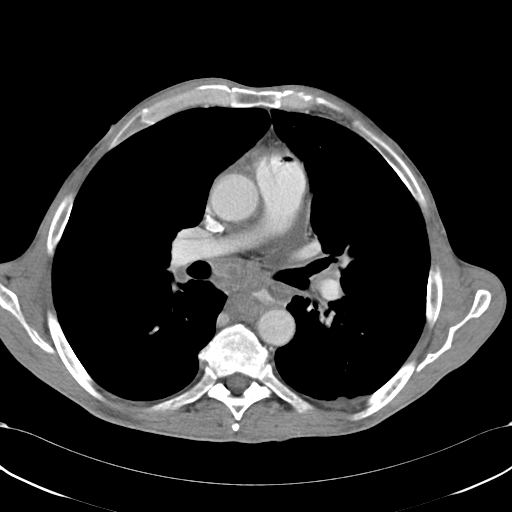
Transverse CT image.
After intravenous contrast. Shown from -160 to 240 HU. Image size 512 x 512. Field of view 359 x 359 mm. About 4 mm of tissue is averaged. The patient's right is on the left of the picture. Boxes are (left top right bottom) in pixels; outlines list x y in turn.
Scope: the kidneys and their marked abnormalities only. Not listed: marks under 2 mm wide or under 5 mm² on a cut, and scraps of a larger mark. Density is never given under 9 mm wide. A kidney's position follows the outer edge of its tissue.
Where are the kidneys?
The slice lies above the level of the kidney, by roughly 18 cm; no kidney tissue is cut.
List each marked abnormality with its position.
None.